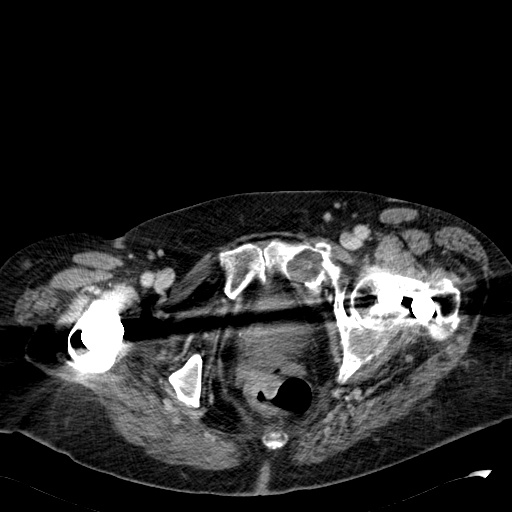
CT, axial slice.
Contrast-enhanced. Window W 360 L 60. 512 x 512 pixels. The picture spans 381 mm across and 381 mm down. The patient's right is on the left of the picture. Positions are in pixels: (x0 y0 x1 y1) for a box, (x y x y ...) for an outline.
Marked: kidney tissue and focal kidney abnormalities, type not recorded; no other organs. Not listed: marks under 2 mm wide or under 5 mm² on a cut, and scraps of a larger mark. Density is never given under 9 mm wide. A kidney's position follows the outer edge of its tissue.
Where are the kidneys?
This slice is about 16 cm below the level of the kidneys and shows no kidney.
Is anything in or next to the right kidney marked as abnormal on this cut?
No.
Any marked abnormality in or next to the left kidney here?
No.